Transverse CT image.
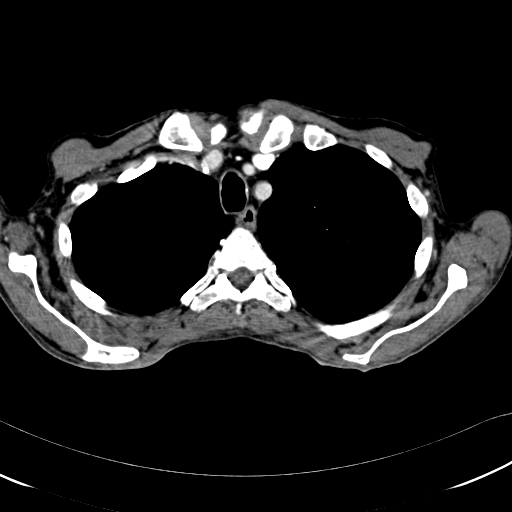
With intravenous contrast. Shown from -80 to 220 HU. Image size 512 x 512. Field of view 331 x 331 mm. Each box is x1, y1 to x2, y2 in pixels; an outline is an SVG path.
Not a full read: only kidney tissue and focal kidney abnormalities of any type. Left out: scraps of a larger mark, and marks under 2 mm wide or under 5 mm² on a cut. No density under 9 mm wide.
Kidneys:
No kidney is on this slice, which lies about 19 cm above the level of the kidneys.